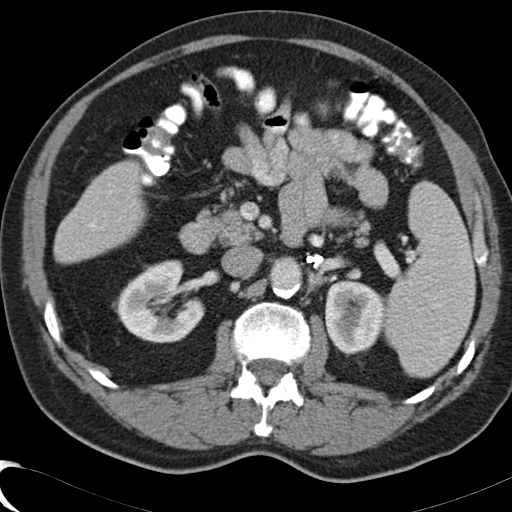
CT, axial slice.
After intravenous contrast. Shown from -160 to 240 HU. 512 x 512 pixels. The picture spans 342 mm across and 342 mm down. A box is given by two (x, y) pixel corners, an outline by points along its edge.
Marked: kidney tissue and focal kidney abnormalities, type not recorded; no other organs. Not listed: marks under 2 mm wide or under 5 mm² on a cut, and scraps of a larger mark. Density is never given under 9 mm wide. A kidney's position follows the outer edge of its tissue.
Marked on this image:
The right renal parenchyma is at (116, 260)-(207, 345). Left kidney tissue: (323, 279)-(387, 355); the slice crosses its upper pole.
No focal abnormality is marked in either kidney on this image.